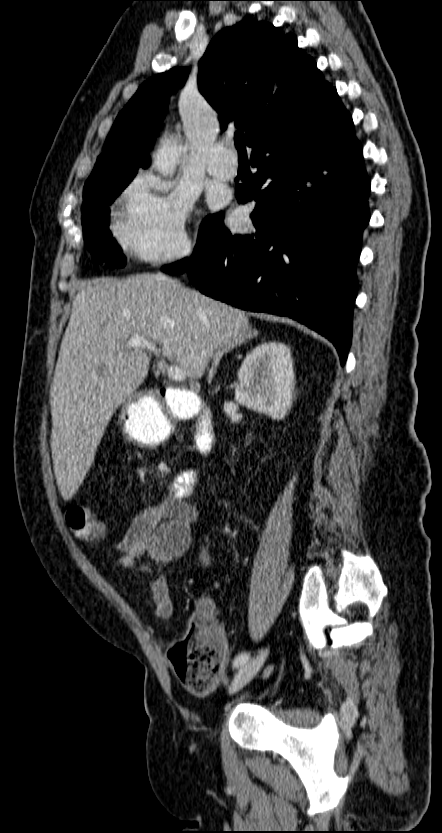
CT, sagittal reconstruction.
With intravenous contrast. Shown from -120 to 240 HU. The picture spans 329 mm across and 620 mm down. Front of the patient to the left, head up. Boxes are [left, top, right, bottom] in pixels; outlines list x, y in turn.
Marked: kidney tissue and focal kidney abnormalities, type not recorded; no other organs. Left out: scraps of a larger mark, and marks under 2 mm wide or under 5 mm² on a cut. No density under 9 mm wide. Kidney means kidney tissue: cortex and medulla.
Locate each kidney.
The right renal parenchyma is at [233, 339, 297, 421].
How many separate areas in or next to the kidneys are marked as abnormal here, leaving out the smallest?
One.
- The right kidney has a lesion of 0.6 x 0.4 cm, anterior part, at [239, 384, 249, 392].